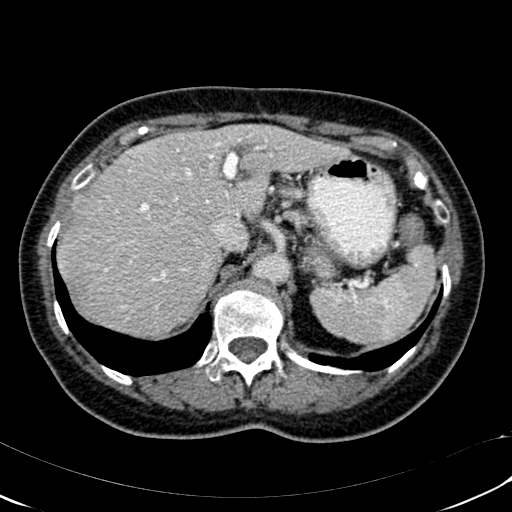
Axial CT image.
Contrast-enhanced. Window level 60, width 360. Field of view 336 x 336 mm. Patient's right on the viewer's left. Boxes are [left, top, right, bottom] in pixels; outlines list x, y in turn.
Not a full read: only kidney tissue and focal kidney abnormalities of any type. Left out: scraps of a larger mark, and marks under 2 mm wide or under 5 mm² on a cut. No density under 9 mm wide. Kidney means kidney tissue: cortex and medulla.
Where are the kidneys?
The slice lies above the level of the kidneys, by less than 3 cm; no kidney tissue is cut.
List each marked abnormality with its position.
None.